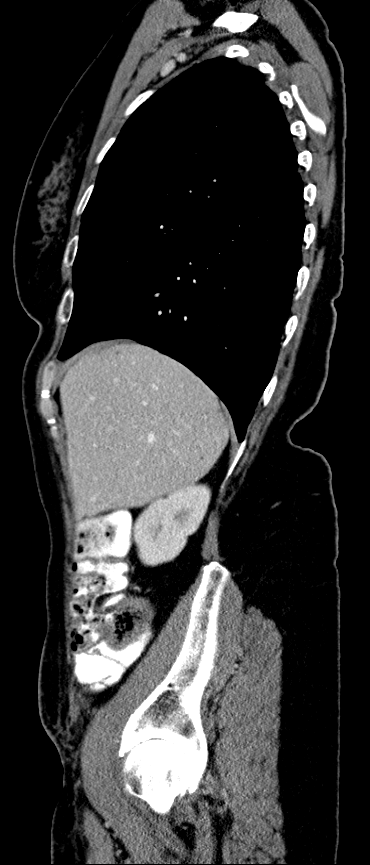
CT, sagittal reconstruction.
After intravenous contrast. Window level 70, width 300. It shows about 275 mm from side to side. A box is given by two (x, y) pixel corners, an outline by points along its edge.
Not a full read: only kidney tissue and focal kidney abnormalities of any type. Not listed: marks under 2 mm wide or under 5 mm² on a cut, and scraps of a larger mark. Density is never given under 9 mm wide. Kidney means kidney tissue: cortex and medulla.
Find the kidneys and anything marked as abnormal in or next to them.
Right kidney tissue: outline (189, 485) (206, 485) (211, 490) (211, 500) (204, 519) (196, 531) (188, 537) (184, 548) (173, 560) (156, 564) (154, 566) (148, 566) (143, 563) (139, 558) (137, 546) (135, 543) (134, 526) (138, 516) (153, 501) (165, 497) (178, 488).
No focal abnormality is marked in the right kidney on this image.